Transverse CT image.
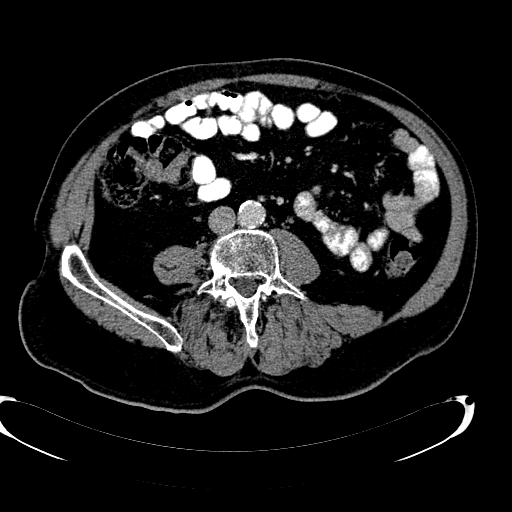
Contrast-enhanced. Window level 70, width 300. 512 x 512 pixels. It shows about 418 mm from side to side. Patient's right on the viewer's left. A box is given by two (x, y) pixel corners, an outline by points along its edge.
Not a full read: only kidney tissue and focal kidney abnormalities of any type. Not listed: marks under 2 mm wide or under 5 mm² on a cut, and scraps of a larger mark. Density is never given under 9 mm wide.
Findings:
This slice is less than 3 cm below the level of the kidneys and shows no kidney.